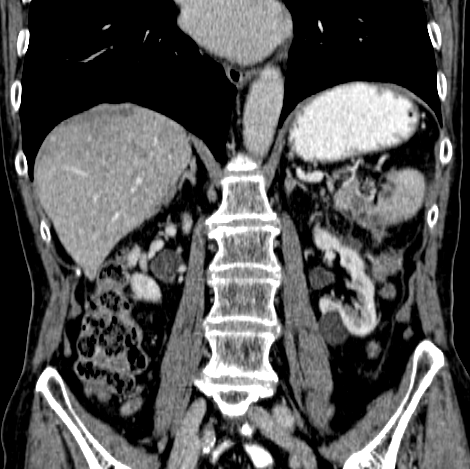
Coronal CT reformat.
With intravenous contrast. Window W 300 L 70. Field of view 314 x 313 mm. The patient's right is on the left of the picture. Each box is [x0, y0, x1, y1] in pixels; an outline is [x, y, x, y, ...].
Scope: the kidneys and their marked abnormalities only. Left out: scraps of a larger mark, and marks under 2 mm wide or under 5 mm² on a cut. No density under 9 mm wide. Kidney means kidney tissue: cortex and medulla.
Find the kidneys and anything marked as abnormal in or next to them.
Right kidney tissue: outline [136, 274, 141, 278, 147, 276, 149, 278, 151, 278, 156, 283, 157, 288, 159, 290, 159, 296, 157, 301, 145, 301, 143, 299, 140, 299, 135, 295, 135, 292, 133, 290, 133, 279]. Left kidney tissue: outline [316, 229, 321, 231, 329, 231, 342, 245, 358, 252, 362, 258, 365, 272, 374, 285, 374, 302, 377, 314, 376, 327, 365, 337, 349, 335, 341, 320, 339, 312, 335, 308, 330, 310, 324, 317, 320, 317, 322, 313, 320, 302, 322, 299, 328, 299, 330, 301, 340, 301, 342, 303, 351, 303, 356, 298, 356, 293, 352, 285, 352, 278, 349, 274, 349, 271, 341, 264, 340, 255, 334, 249, 319, 249, 317, 237, 314, 233].
[{"finding": "focal lesion", "kidney": "left", "site": "medial lower pole", "size": "25 by 22 mm", "density": "about 10 HU inside, near water density", "location": "[315, 307, 349, 347]"}]
No focal abnormality is marked in the right kidney on this image.